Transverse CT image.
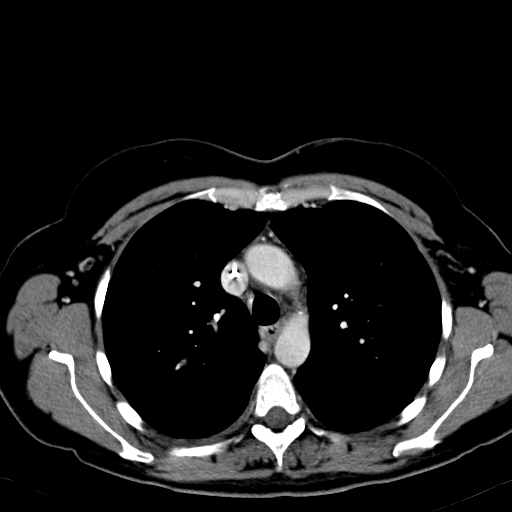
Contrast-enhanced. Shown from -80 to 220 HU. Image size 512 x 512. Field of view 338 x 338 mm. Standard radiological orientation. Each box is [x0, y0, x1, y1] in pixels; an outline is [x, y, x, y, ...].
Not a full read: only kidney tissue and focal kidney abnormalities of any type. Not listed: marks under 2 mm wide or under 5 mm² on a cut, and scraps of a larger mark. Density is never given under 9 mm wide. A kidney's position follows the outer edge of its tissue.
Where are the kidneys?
No kidney is on this slice, which lies roughly 16 cm above the level of the kidneys.
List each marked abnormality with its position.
None.